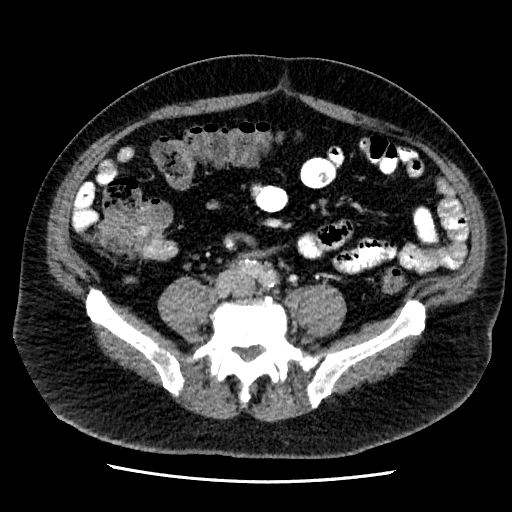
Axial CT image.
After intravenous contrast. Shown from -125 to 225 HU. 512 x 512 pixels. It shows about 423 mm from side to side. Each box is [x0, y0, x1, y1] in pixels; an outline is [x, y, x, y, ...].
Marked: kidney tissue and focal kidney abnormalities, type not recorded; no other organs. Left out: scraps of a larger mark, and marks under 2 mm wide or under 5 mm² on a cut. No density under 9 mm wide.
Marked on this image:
This slice is less than 3 cm below the level of the kidneys and shows no kidney.